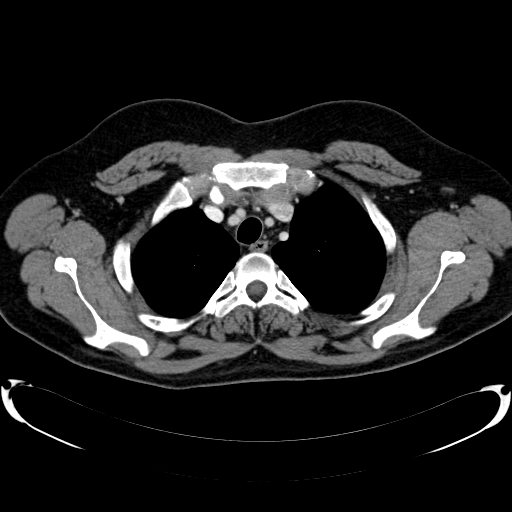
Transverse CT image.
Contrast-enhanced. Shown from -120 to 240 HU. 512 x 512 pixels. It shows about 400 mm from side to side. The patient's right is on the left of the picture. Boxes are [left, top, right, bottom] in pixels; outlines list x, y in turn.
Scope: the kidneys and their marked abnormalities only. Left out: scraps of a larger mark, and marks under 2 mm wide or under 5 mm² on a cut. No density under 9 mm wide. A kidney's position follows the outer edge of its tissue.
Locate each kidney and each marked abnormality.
The slice lies above the level of the kidneys, by roughly 24 cm; no kidney tissue is cut.